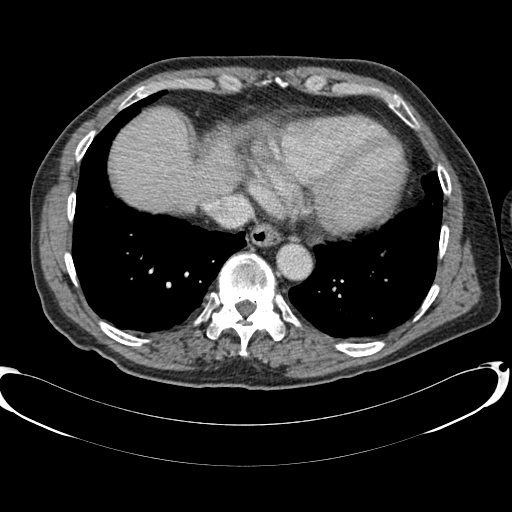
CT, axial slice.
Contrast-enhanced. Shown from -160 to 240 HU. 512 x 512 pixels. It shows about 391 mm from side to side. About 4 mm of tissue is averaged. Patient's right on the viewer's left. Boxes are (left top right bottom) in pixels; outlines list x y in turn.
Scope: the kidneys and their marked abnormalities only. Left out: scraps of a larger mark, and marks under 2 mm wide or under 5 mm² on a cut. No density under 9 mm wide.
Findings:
The slice lies above the level of the kidneys, by roughly 6 cm; no kidney tissue is cut.